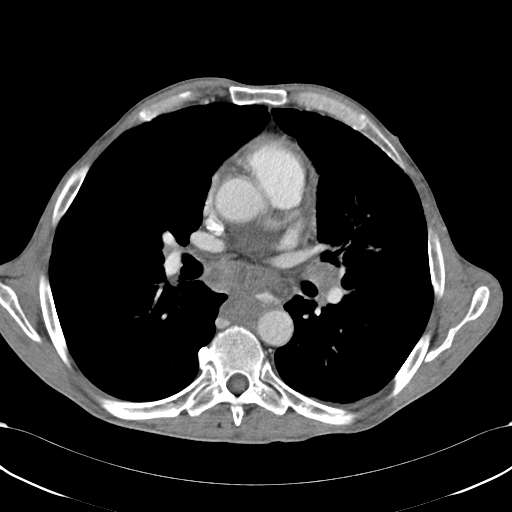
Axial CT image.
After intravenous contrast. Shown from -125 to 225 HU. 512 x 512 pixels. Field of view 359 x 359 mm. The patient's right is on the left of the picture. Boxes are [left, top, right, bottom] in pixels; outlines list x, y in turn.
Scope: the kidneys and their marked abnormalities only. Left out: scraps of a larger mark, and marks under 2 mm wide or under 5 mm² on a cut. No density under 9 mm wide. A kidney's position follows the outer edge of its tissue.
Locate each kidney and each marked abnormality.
This slice is roughly 17 cm above the level of the kidney and shows no kidney.